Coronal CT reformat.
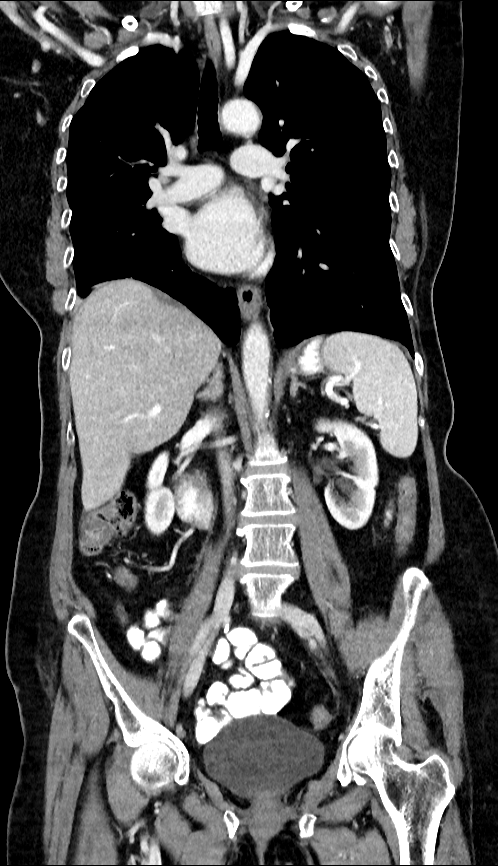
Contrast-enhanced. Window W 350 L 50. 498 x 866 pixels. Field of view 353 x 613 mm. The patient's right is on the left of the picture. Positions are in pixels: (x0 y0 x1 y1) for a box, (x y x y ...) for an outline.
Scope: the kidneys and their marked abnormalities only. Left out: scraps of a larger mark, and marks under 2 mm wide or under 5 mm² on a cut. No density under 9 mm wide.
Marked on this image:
Right kidney tissue: (143 451 176 533). Left kidney (316 421 380 531).
No focal abnormality is marked in the right kidney on this image.